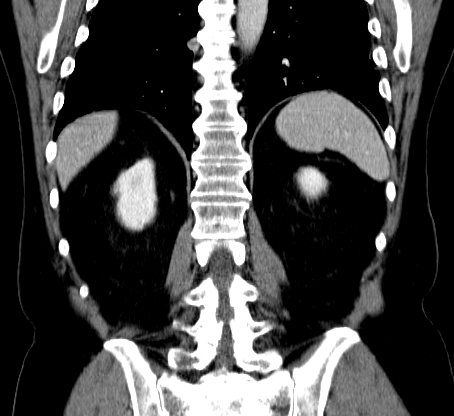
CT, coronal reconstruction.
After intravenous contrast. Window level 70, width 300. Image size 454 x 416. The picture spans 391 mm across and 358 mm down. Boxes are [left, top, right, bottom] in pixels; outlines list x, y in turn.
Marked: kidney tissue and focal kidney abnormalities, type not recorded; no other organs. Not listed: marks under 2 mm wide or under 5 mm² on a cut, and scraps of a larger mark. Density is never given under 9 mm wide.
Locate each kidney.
The right renal parenchyma is at [112, 157, 158, 232]. Left kidney [296, 165, 329, 199].
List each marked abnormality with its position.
No focal abnormality is marked in either kidney on this image.